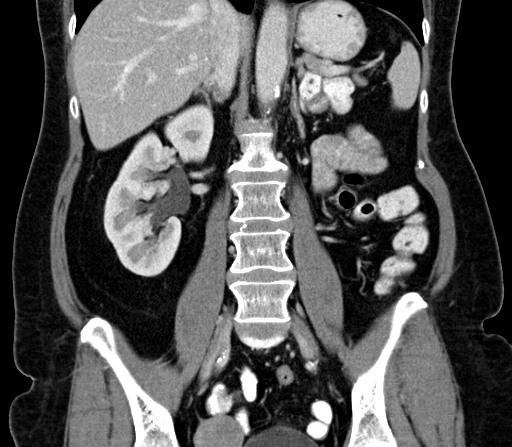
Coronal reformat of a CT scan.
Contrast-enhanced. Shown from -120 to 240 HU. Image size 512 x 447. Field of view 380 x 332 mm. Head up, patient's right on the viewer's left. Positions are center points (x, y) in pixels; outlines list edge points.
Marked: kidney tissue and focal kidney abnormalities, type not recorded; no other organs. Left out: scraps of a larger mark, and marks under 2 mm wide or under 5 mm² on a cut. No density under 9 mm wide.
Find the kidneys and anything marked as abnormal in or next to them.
Right kidney tissue: in two parts, outline (148, 133) (155, 134) (162, 142) (164, 146) (163, 160) (166, 163) (167, 168) (151, 176) (151, 178) (156, 184) (156, 189) (149, 198) (141, 202) (139, 207) (141, 216) (152, 227) (154, 231) (154, 236) (147, 237) (144, 239) (147, 241) (155, 241) (165, 228) (166, 221) (171, 218) (179, 220) (182, 225) (182, 236) (174, 257) (165, 271) (161, 275) (154, 277) (137, 275) (128, 270) (119, 262) (117, 253) (107, 238) (104, 228) (104, 208) (109, 195) (110, 186) (116, 179) (121, 166) (135, 144) (140, 138) and outline (197, 105) (205, 105) (209, 107) (212, 111) (214, 120) (213, 138) (209, 146) (207, 155) (202, 161) (185, 162) (181, 160) (175, 149) (167, 139) (164, 127) (177, 114). The left kidney is absent.
The right kidney shows no marked focal lesion here.